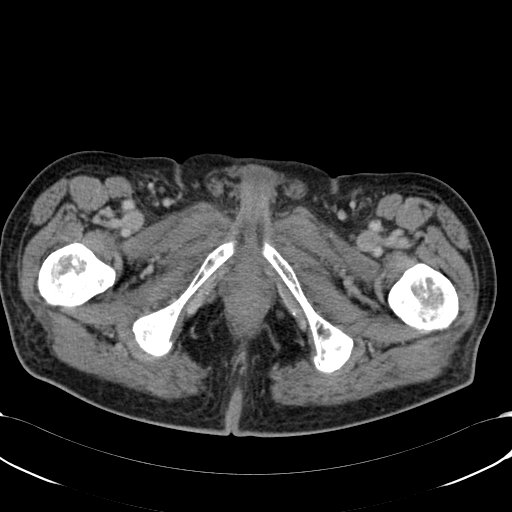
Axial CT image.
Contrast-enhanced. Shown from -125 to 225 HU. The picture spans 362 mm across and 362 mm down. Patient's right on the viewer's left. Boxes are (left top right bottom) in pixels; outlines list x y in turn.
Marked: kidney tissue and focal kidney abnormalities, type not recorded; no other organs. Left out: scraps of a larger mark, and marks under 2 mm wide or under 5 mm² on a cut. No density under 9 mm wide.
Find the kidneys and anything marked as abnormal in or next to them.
No kidney is on this slice, which lies roughly 21 cm below the level of the kidneys.